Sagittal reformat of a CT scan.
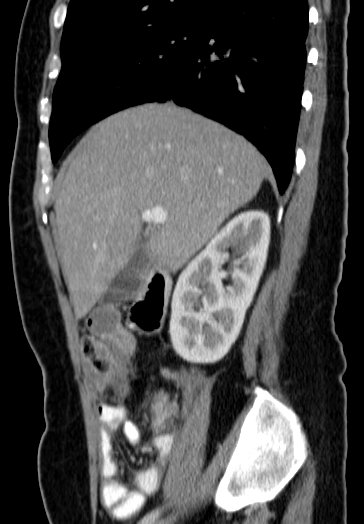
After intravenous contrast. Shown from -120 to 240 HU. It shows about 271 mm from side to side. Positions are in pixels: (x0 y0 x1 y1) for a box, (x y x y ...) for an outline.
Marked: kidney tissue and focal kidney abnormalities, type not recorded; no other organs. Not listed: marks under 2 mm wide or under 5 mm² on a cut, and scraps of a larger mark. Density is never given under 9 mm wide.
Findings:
Right kidney (168 207 272 367).
No abnormality is recorded in the right kidney on this cut.